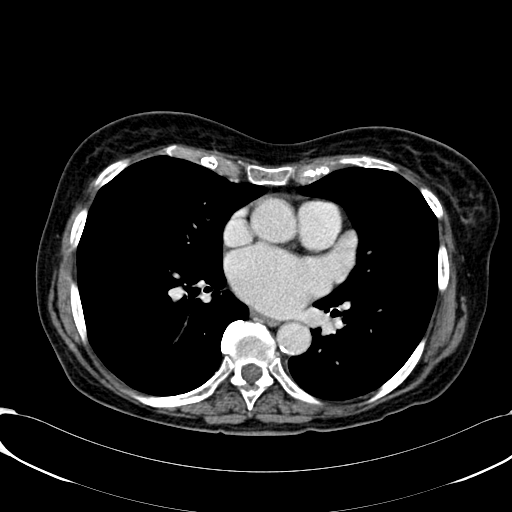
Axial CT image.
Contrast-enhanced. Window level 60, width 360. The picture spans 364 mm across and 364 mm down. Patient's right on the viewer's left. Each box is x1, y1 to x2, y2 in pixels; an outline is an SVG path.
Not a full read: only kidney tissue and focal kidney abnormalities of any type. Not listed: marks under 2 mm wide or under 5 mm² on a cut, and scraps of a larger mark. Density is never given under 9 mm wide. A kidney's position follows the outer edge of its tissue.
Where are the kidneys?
The slice lies above the level of the kidneys, by roughly 14 cm; no kidney tissue is cut.
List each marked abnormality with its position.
None.